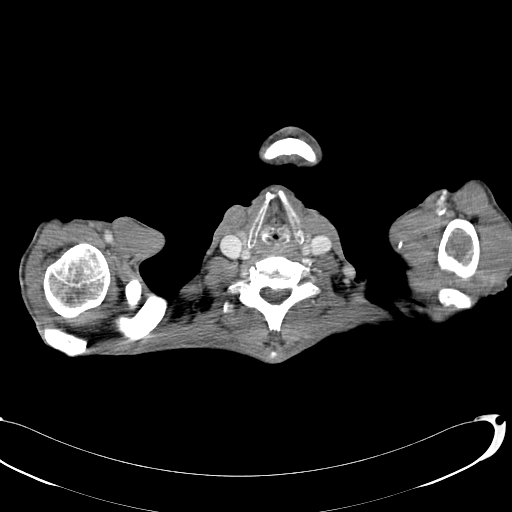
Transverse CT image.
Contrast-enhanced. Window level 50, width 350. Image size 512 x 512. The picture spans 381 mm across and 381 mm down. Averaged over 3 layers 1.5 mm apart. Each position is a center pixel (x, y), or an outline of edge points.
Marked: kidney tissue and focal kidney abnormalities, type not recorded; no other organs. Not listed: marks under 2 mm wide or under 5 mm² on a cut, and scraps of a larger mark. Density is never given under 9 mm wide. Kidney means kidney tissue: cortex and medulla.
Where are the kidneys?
This slice is about 35 cm above the level of the kidney and shows no kidney.
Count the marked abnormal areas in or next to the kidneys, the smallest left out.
None.